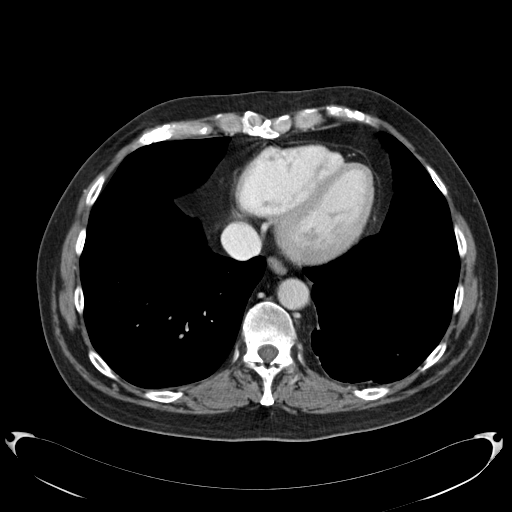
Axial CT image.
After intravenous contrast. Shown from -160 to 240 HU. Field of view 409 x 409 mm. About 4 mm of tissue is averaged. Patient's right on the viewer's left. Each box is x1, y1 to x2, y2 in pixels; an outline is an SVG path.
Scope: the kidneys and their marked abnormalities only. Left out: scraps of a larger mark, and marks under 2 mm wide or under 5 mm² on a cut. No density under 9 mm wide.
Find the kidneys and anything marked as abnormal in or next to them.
This slice is roughly 3 cm above the level of the kidneys and shows no kidney.